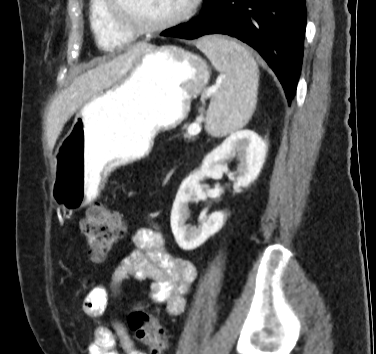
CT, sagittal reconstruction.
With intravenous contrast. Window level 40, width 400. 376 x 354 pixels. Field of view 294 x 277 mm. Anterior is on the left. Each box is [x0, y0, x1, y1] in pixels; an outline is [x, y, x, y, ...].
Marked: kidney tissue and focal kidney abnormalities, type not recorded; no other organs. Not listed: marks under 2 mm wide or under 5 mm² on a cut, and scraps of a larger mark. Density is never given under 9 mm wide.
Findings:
The left renal parenchyma is at [168, 127, 269, 252].
The left kidney shows no marked focal lesion here.